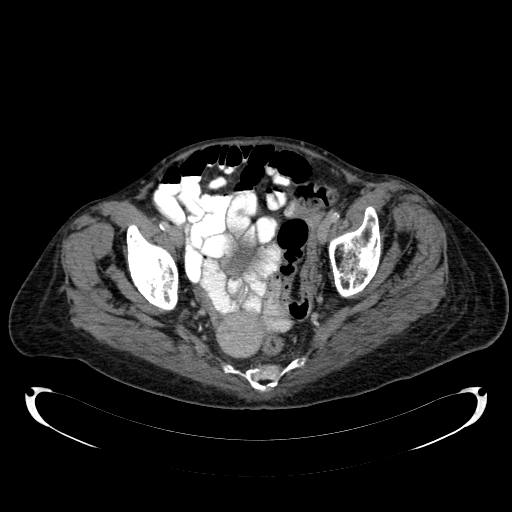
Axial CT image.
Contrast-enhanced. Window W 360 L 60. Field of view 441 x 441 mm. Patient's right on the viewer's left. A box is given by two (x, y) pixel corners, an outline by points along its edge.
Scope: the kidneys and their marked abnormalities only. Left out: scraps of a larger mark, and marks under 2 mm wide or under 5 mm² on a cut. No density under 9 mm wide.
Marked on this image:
The slice lies below the level of the kidneys, by about 8 cm; no kidney tissue is cut.